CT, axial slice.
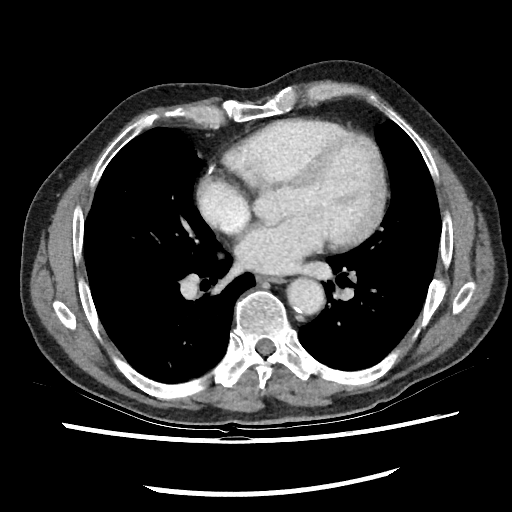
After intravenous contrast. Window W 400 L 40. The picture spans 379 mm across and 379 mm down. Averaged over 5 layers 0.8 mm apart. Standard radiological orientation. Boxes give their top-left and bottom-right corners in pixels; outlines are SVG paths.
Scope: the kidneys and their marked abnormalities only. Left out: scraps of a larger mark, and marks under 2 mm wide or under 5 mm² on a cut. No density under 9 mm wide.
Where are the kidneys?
No kidney is on this slice, which lies roughly 12 cm above the level of the kidneys.
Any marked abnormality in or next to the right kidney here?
No.
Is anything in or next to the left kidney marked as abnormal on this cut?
No.